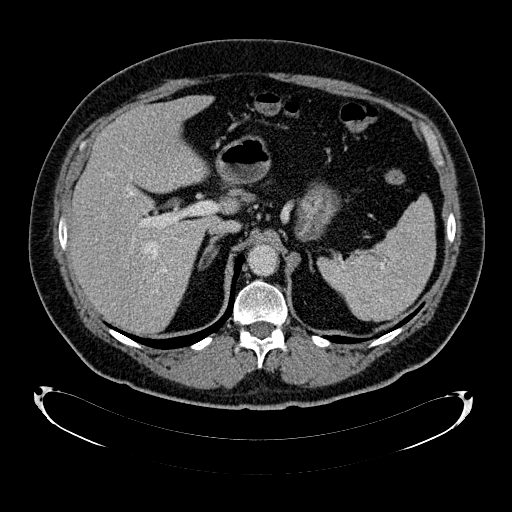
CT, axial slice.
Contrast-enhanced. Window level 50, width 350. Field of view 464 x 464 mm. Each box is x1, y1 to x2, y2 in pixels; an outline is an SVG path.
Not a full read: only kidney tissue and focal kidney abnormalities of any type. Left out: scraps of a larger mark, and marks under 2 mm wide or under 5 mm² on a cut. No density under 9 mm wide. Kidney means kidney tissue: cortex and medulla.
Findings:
No kidney is on this slice, which lies less than 3 cm above the level of the kidneys.